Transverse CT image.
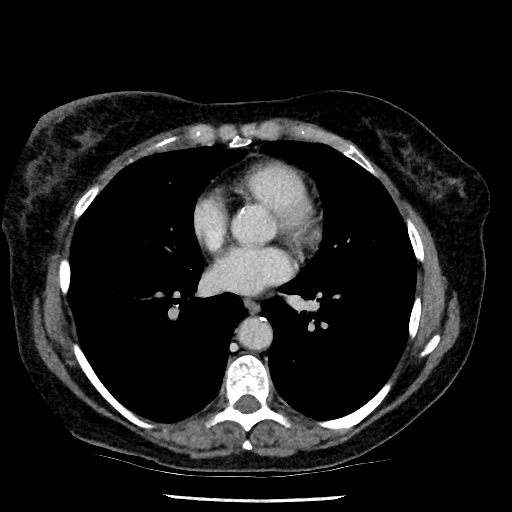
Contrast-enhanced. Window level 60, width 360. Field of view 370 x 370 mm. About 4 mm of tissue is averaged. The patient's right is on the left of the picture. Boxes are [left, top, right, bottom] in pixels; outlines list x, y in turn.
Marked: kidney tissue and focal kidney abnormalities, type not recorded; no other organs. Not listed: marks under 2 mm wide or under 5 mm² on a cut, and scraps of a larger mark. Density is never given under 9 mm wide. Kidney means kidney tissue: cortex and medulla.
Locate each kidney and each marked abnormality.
The slice lies above the level of the kidneys, by roughly 12 cm; no kidney tissue is cut.